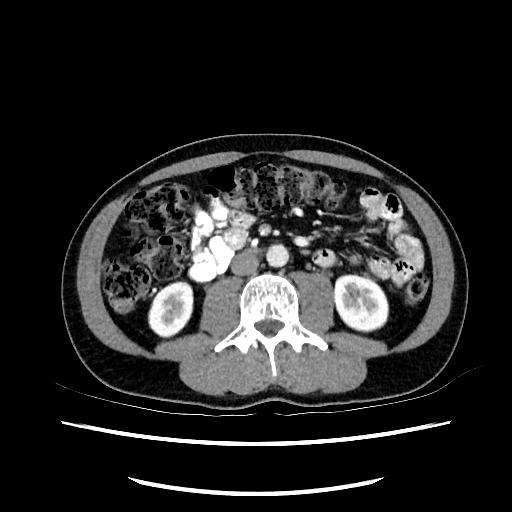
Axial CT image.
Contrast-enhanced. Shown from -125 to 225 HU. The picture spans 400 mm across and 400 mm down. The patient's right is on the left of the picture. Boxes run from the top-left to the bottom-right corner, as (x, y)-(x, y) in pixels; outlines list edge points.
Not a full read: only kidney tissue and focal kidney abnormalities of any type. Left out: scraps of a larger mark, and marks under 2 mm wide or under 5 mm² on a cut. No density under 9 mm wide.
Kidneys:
The right renal parenchyma is at (148, 280)-(196, 339); the slice crosses its lower pole. The left renal parenchyma is at (333, 273)-(390, 334), at the level of its lower pole.
No focal abnormality is marked in either kidney on this image.